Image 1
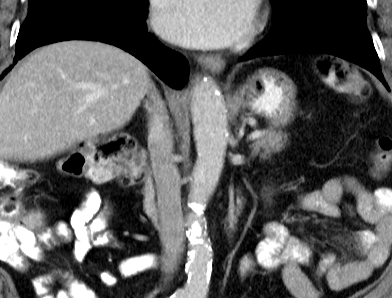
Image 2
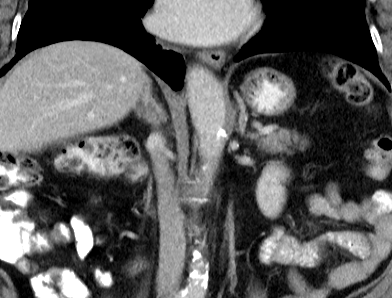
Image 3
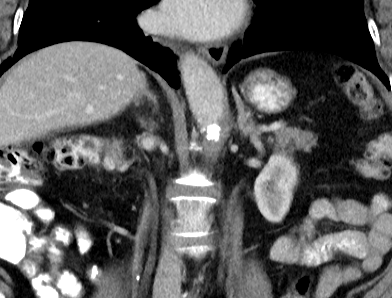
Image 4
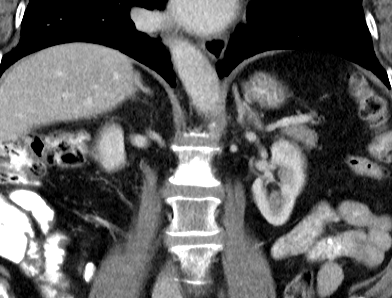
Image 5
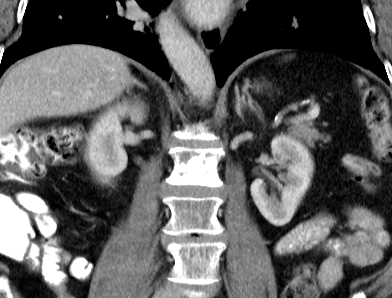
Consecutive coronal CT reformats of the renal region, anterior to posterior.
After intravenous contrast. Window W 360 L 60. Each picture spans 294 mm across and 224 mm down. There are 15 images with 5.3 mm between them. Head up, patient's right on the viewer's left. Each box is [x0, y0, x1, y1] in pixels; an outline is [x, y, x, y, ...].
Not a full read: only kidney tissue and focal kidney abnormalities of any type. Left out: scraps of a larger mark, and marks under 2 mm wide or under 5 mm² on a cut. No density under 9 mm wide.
Left kidney: first seen on image 2. The right kidney comes into view on image 4. Images 1 to 5: no focal abnormality recorded.
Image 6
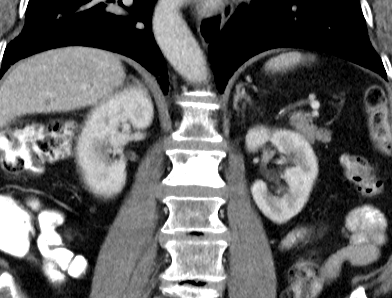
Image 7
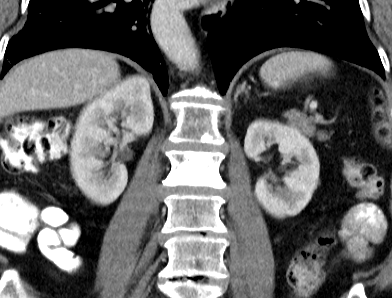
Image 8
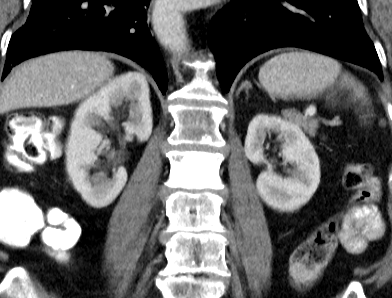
On image 8, right kidney [63, 70, 155, 210] and left kidney [243, 112, 322, 213]. No focal abnormality is marked on images 6 to 8.
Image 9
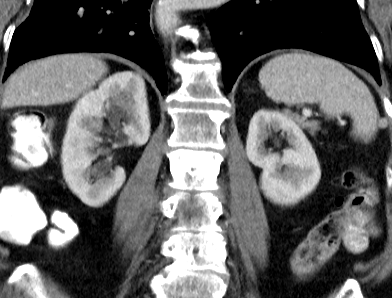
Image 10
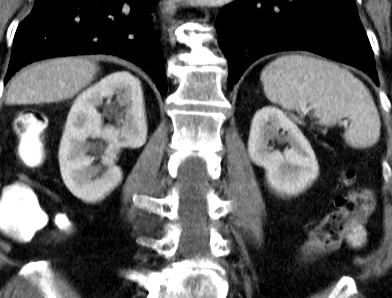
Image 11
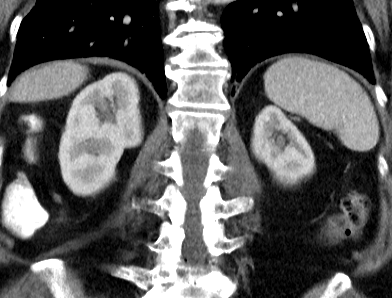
Image 9: right kidney [59, 68, 152, 209] and left kidney [244, 108, 323, 208]. No focal abnormality is marked on images 9 to 11.
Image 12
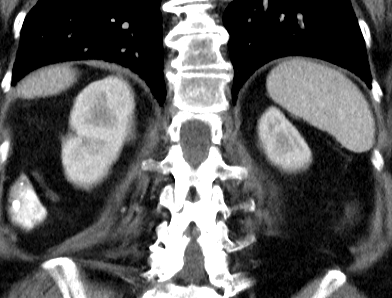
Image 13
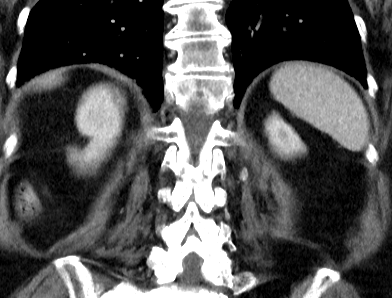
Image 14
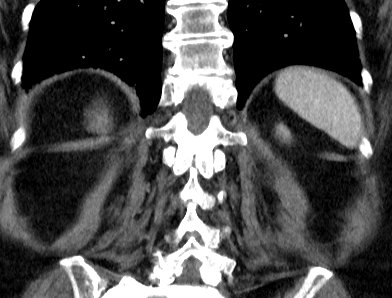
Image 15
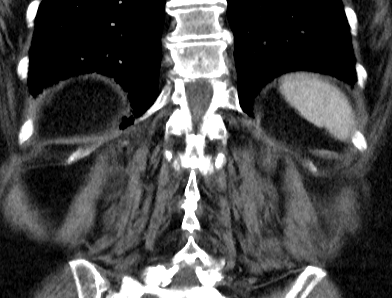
On image 13, right kidney [68, 82, 126, 170] and left kidney [263, 112, 308, 159]. Images 12 to 15: no focal abnormality recorded. Left kidney: last seen on image 14. Right kidney: last seen on image 14.
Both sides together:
Right kidney: about 10.5 cm long, about 140 mL of kidney tissue, no marked focal abnormalities.
The left kidney measures about 10 cm from pole to pole (tissue volume about 110 mL), with no marked focal abnormalities.